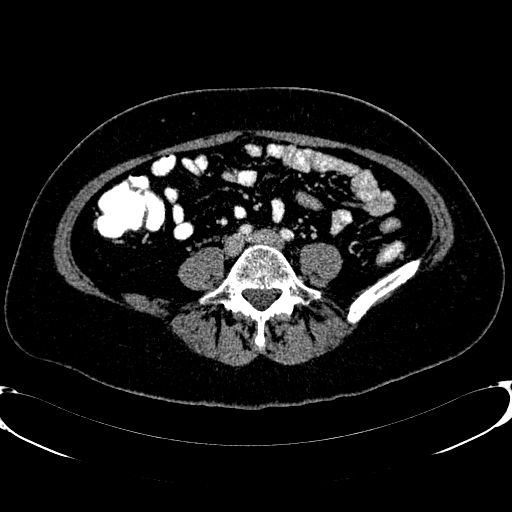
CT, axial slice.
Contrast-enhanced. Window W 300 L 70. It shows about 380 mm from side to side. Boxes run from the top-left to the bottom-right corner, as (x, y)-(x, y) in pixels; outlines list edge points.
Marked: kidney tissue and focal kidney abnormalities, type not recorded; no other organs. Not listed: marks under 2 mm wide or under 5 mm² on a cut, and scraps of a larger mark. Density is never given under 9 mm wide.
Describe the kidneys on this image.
The slice lies below the level of the kidney, by less than 3 cm; no kidney tissue is cut.